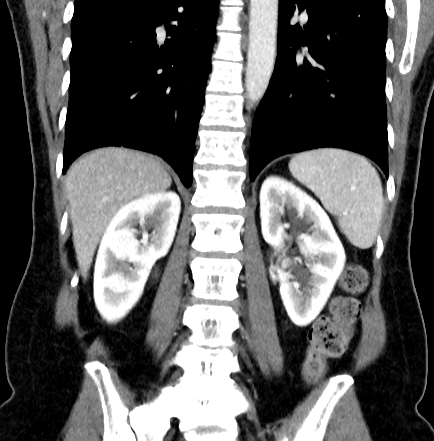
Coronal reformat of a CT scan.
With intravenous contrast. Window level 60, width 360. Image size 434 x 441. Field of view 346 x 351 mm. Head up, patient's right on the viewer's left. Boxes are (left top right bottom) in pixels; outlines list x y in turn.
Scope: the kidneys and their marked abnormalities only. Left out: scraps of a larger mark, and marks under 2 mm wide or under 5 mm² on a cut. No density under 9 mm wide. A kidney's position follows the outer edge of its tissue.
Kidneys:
The right renal parenchyma is at (91 190 183 324). Left kidney tissue: (258 174 347 328).
No lesion is recorded in either kidney on this cut.